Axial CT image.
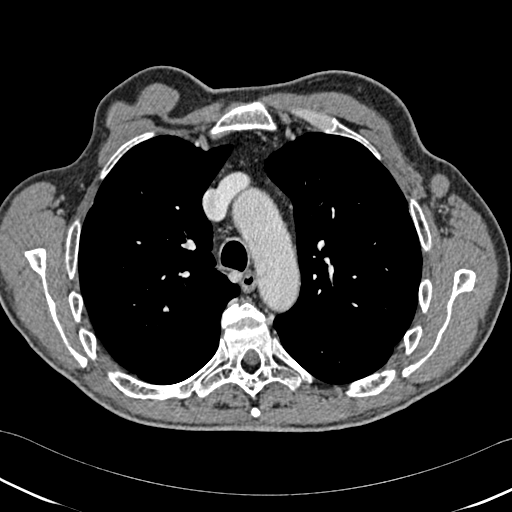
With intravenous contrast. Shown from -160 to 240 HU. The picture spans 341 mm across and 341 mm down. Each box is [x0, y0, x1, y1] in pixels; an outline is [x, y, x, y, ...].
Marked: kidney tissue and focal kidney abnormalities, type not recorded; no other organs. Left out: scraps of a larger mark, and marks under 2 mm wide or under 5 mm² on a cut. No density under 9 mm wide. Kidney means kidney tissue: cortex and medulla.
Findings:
No kidney is on this slice, which lies roughly 17 cm above the level of the kidneys.